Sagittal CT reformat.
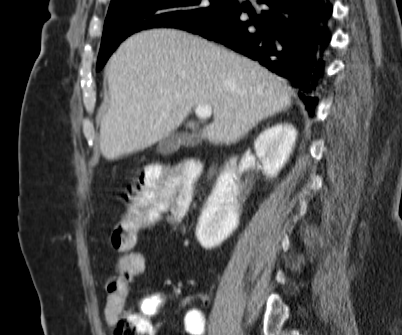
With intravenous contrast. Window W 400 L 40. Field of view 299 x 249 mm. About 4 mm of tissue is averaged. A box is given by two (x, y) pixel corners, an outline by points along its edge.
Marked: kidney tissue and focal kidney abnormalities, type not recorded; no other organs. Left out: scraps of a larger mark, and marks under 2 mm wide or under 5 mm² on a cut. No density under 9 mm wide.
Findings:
Right kidney tissue: in two parts, outline (230, 165) (234, 166) (237, 170) (237, 177) (234, 182) (233, 191) (234, 194) (241, 200) (238, 222) (232, 233) (219, 246) (213, 249) (205, 249) (201, 246) (196, 236) (198, 220) (209, 197) (215, 190) (223, 172) and outline (279, 123) (294, 125) (297, 130) (296, 140) (294, 143) (294, 147) (290, 153) (290, 156) (286, 161) (284, 167) (275, 177) (267, 177) (262, 169) (261, 161) (257, 157) (255, 144) (257, 139) (264, 131) (274, 127).
No focal abnormality is marked in the right kidney on this image.